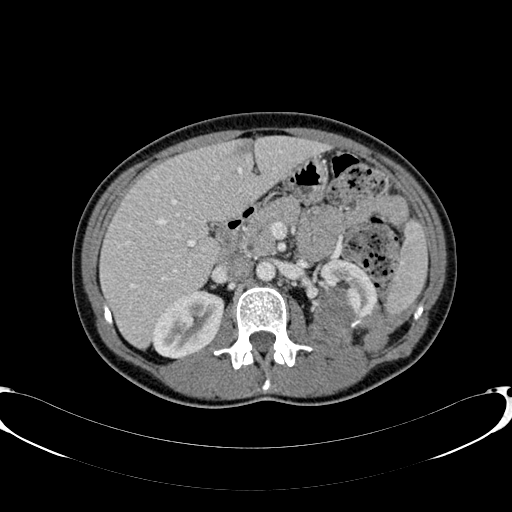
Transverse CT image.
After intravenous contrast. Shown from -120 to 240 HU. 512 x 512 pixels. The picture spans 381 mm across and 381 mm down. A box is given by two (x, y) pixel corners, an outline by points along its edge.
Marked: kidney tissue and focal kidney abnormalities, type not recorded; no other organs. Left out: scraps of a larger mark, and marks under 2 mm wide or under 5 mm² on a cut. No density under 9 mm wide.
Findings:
Right kidney tissue: outline (197, 292) (208, 292) (221, 297) (223, 300) (223, 313) (221, 317) (221, 322) (214, 337) (208, 344) (202, 347) (200, 350) (191, 353) (183, 358) (170, 358) (161, 355) (155, 349) (154, 336) (158, 322) (163, 312) (166, 308) (176, 301); the slice crosses its upper pole. Left kidney tissue: outline (329, 261) (344, 261) (351, 263) (365, 273) (367, 278) (369, 278) (372, 283) (376, 296) (375, 306) (372, 312) (368, 316) (366, 315) (364, 317) (364, 324) (362, 324) (361, 326) (351, 326) (351, 322) (354, 317) (354, 308) (348, 300) (347, 291) (345, 289) (338, 287) (330, 289) (322, 277) (322, 271) (326, 263).
75 x 53 mm focal abnormality of the left kidney, outline (334, 287) (346, 289) (348, 292) (348, 299) (354, 307) (354, 318) (351, 323) (351, 325) (353, 327) (361, 326) (361, 324) (364, 323) (364, 316) (367, 316) (372, 311) (376, 302) (380, 304) (382, 314) (392, 312) (396, 315) (396, 317) (404, 314) (407, 314) (409, 318) (406, 322) (391, 332) (387, 337) (389, 341) (383, 348) (373, 353) (365, 352) (362, 349) (365, 343) (363, 336) (368, 332) (368, 330) (366, 328) (362, 327) (356, 329) (353, 332) (353, 341) (352, 346) (350, 348) (337, 350) (332, 349) (326, 341) (312, 337) (309, 334) (309, 329) (310, 325) (314, 320) (314, 312) (319, 305) (320, 292) (322, 290) (329, 290); average density 60 HU, darker than the nearby kidney tissue (about 140 HU).
No focal abnormality is marked in the right kidney on this image.